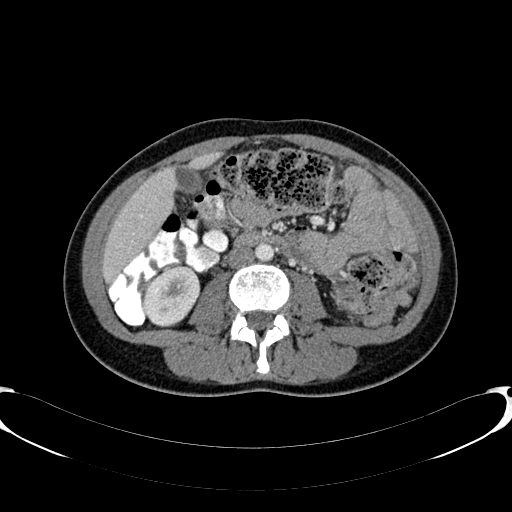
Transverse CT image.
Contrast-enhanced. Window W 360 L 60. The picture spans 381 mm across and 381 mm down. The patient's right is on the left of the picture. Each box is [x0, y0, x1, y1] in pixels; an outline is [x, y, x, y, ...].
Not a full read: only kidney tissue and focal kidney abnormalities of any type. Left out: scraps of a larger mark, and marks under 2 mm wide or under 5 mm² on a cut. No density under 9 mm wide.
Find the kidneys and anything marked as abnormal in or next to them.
Right kidney [141, 266, 203, 327], cut through its lower pole. On the left, this cut meets only the focal lesion; it joins the kidney tissue on other slices.
Left renal focal lesion, at [336, 282, 353, 298]; seen only at its margin on this cut.
No focal abnormality is marked in the right kidney on this image.